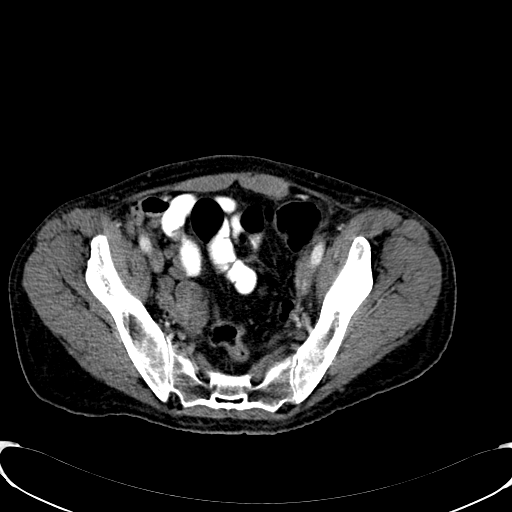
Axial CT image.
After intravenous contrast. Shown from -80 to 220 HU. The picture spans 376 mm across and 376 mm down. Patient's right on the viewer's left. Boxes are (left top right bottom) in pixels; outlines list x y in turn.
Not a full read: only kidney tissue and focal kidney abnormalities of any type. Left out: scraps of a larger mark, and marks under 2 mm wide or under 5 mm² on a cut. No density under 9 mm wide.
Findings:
No kidney is on this slice, which lies about 11 cm below the level of the kidneys.